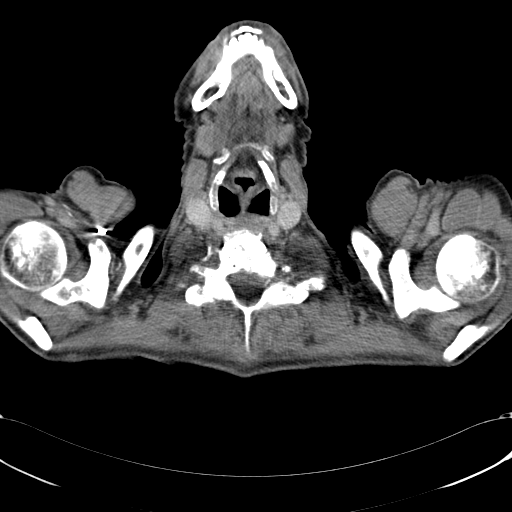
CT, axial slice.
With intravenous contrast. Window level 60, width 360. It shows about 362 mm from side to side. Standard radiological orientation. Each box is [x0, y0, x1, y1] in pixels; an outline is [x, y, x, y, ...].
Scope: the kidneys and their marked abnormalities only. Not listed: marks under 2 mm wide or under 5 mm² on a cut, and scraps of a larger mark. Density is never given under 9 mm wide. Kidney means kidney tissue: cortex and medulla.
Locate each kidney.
This slice is roughly 30 cm above the level of the kidneys and shows no kidney.
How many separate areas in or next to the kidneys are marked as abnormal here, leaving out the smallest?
None.